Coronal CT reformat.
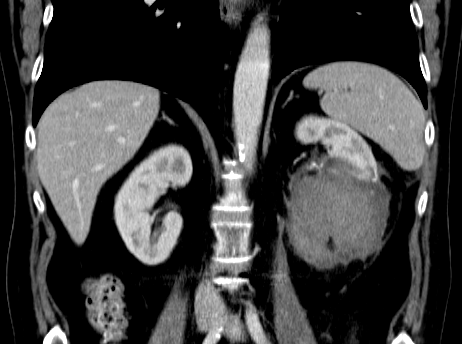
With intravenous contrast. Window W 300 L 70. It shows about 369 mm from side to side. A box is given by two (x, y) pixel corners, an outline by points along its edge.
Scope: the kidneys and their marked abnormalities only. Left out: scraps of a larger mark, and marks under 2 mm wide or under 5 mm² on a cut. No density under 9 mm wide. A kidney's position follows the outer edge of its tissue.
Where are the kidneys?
Right kidney tissue: outline (168, 145) (179, 145) (186, 149) (190, 155) (193, 172) (190, 180) (185, 186) (174, 186) (171, 183) (169, 183) (165, 186) (161, 191) (160, 196) (152, 206) (150, 211) (150, 214) (152, 216) (150, 235) (153, 239) (160, 233) (163, 220) (166, 214) (170, 211) (179, 212) (182, 219) (182, 226) (178, 239) (169, 257) (159, 265) (146, 265) (135, 257) (123, 242) (115, 220) (115, 202) (118, 192) (135, 168) (152, 153). Left kidney tissue: outline (307, 116) (330, 118) (337, 122) (341, 122) (363, 137) (370, 146) (375, 160) (379, 165) (380, 182) (375, 182) (375, 178) (372, 176) (371, 172) (364, 172) (359, 169) (355, 169) (352, 165) (338, 159) (337, 157) (329, 156) (326, 153) (325, 145) (322, 141) (315, 141) (309, 144) (303, 144) (300, 142) (297, 138) (297, 125) (303, 118).
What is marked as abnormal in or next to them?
Focal abnormality of the left kidney, 91 by 88 mm, outline (323, 156) (338, 157) (339, 159) (353, 165) (356, 169) (360, 169) (365, 172) (372, 172) (372, 175) (375, 177) (375, 181) (381, 182) (388, 193) (387, 222) (383, 231) (383, 236) (381, 238) (382, 246) (380, 248) (380, 251) (375, 252) (372, 255) (368, 256) (366, 259) (355, 259) (348, 263) (335, 266) (332, 269) (317, 268) (296, 253) (296, 246) (293, 244) (292, 239) (288, 234) (288, 216) (286, 208) (286, 200) (290, 193) (292, 183) (297, 173) (307, 162); average density 55 HU, lower than the kidney tissue beside it (about 130 HU).
The right kidney shows no marked focal abnormality here.